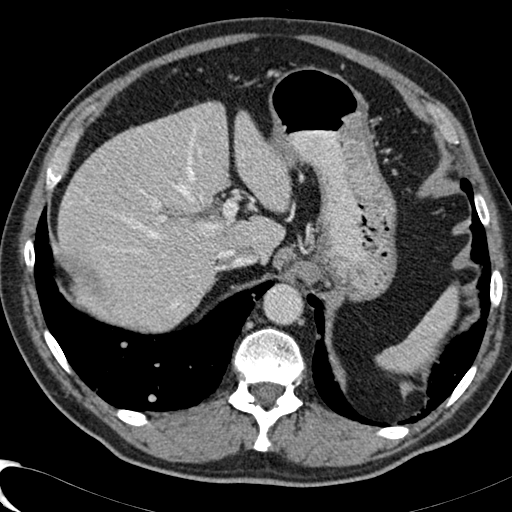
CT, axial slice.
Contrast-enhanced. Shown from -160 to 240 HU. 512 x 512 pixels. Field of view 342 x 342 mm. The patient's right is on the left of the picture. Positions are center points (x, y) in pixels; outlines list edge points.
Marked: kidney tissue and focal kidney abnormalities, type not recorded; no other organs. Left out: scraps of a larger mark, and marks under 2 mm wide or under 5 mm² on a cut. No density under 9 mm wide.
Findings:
The slice lies above the level of the kidneys, by about 3 cm; no kidney tissue is cut.